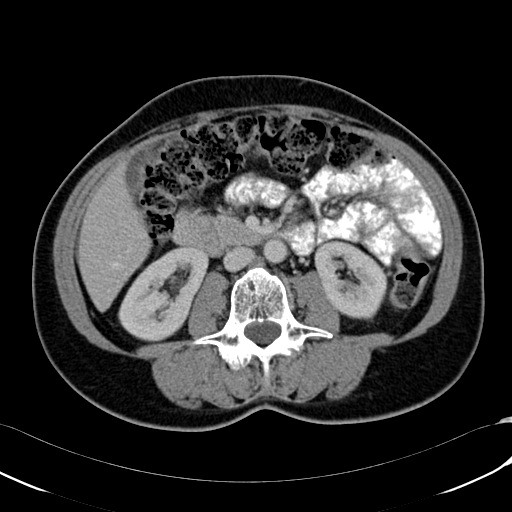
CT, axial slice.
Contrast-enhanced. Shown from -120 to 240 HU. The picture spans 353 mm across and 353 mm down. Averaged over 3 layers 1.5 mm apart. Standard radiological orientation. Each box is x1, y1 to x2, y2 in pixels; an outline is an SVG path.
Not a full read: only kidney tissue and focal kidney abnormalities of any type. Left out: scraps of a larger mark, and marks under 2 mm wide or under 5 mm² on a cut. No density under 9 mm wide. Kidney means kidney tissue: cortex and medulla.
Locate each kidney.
The right renal parenchyma is at x1=117 y1=246 x2=210 y2=341. The left renal parenchyma is at x1=313 y1=240 x2=388 y2=321; the slice crosses its lower third.
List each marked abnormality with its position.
No focal lesion is recorded in either kidney on this cut.